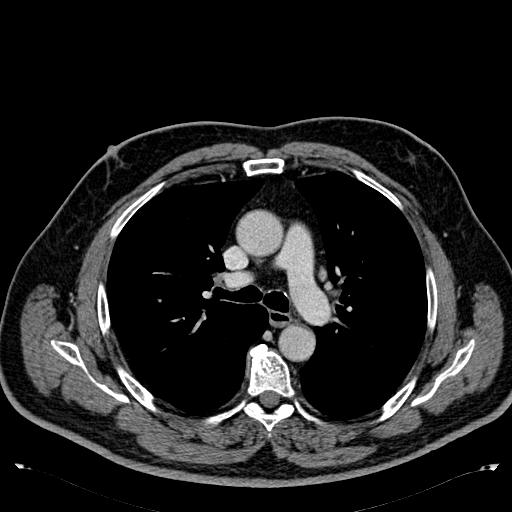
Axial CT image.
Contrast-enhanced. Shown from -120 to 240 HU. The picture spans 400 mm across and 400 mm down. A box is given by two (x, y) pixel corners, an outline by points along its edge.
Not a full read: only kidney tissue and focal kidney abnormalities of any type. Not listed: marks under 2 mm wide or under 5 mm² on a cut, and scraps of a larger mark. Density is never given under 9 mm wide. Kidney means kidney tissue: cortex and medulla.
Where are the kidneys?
The slice lies above the level of the kidneys, by roughly 16 cm; no kidney tissue is cut.
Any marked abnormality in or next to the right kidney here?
No.
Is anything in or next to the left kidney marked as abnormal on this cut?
No.